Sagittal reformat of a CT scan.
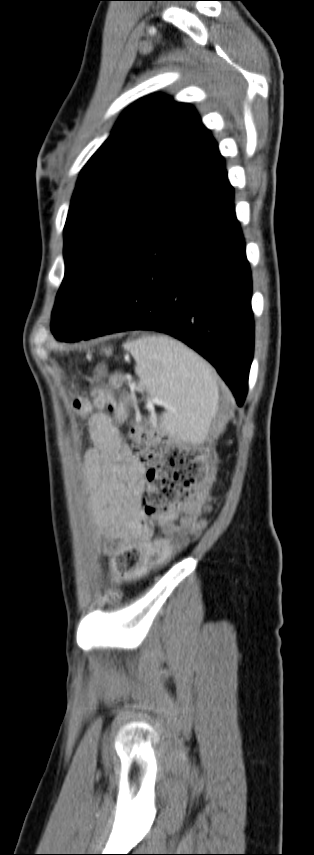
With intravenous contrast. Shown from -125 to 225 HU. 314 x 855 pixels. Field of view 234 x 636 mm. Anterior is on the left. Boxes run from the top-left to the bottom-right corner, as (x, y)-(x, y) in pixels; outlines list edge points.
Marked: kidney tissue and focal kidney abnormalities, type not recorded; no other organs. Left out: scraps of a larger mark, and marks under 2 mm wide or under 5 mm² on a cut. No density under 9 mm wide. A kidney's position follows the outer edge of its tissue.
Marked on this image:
On the left, this cut meets only the abnormality; it joins the kidney tissue on other slices.
Abnormality of the left kidney, 18 by 6 mm, at (186, 481)-(212, 491).
Abnormality of the left kidney, 35 by 17 mm, outline (220, 391) (226, 391) (231, 394) (229, 396) (233, 400) (232, 404) (233, 405) (234, 417) (230, 419) (230, 421) (226, 425) (225, 431) (222, 435) (220, 436) (207, 435) (209, 432) (210, 426) (212, 424) (212, 419) (216, 416) (217, 408) (219, 404) (222, 402) (220, 401) (220, 394) (219, 393); about 65 HU inside.